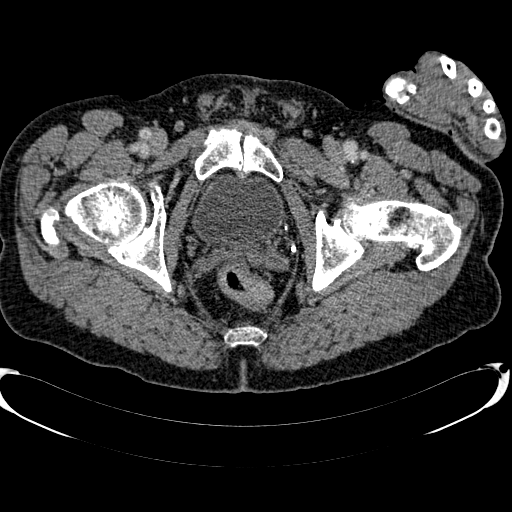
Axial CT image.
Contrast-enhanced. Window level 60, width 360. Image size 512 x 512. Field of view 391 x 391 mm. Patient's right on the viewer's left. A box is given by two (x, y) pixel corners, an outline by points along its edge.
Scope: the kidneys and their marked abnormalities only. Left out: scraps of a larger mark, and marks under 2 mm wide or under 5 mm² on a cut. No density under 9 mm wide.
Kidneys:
The slice lies below the level of the kidneys, by about 18 cm; no kidney tissue is cut.